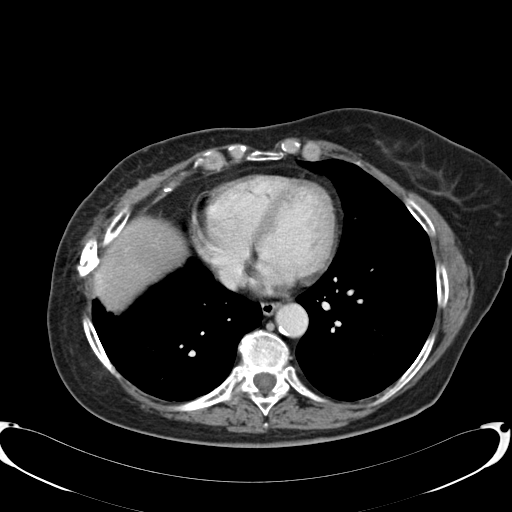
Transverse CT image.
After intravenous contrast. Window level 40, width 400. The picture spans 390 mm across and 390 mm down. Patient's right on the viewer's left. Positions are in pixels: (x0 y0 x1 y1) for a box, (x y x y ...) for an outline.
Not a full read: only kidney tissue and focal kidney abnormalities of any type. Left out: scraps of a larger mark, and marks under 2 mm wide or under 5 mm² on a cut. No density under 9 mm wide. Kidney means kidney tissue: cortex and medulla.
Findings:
No kidney is on this slice, which lies roughly 9 cm above the level of the kidney.